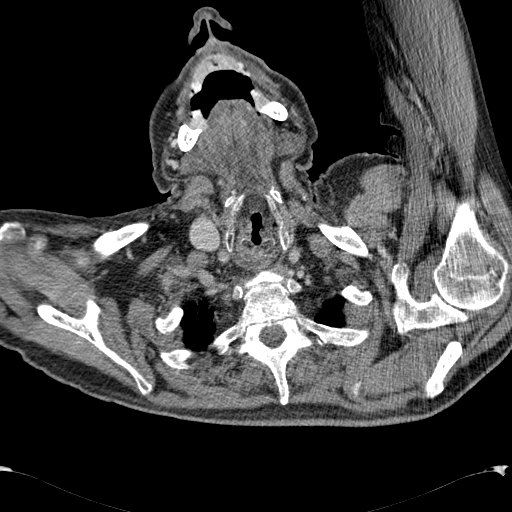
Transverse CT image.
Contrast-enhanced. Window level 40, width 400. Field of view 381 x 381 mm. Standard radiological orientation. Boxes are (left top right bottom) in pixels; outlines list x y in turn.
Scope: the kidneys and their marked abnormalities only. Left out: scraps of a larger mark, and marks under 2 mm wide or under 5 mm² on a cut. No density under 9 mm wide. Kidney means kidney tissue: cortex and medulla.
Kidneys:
This slice is about 26 cm above the level of the kidneys and shows no kidney.